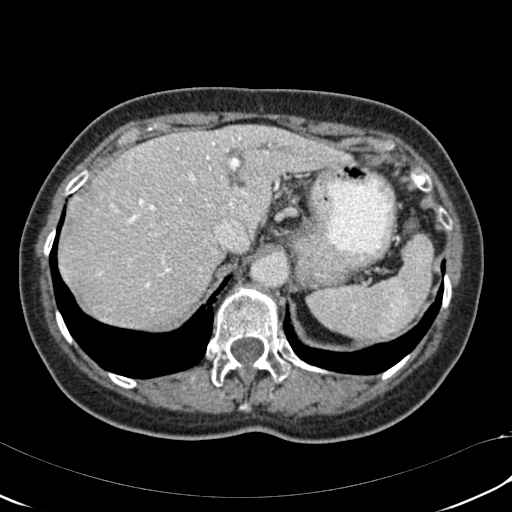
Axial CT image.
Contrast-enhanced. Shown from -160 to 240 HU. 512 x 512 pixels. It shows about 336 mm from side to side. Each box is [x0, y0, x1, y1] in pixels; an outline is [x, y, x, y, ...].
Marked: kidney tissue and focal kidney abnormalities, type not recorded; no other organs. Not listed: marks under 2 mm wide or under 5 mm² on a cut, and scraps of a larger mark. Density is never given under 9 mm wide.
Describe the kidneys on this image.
No kidney is on this slice, which lies less than 3 cm above the level of the kidneys.